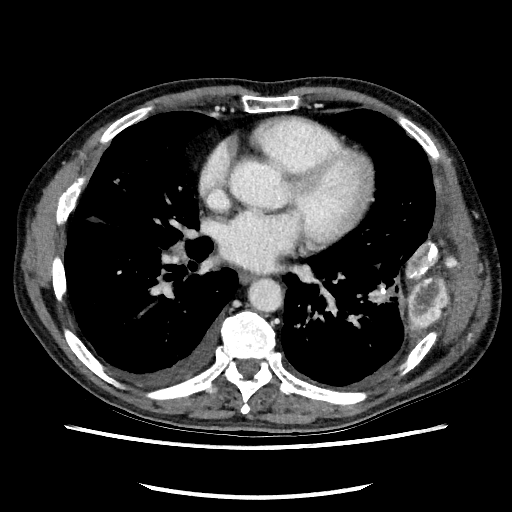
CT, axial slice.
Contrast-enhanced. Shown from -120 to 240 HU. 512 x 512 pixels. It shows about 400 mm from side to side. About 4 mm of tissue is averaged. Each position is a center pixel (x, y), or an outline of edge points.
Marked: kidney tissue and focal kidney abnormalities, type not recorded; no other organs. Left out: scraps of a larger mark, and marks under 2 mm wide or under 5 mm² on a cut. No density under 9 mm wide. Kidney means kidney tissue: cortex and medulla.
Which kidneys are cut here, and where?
This slice is roughly 9 cm above the level of the kidneys and shows no kidney.
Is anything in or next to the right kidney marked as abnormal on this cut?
No.
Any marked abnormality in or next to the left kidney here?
No.